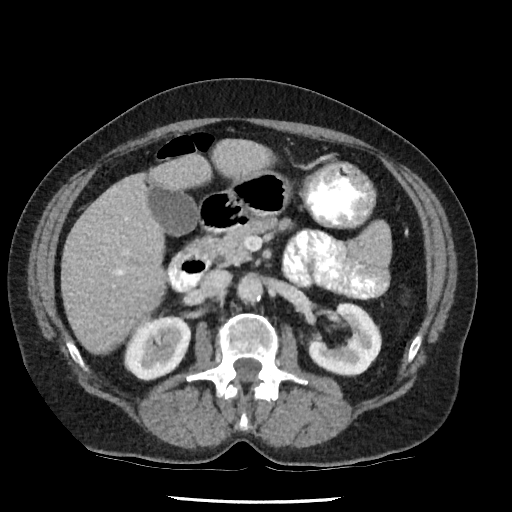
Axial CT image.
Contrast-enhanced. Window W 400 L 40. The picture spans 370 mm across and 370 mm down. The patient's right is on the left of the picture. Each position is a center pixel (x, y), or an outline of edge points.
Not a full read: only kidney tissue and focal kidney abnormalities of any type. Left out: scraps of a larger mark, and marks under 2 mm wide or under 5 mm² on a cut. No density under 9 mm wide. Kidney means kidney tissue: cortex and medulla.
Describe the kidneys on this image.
Right kidney tissue: outline (165, 317) (179, 318) (185, 322) (191, 332) (189, 346) (187, 348) (185, 355) (169, 373) (166, 373) (154, 379) (141, 379) (135, 373) (129, 370) (126, 365) (127, 348) (130, 344) (133, 335) (147, 321) (157, 321) (158, 321) (156, 319) (161, 319), cut through its upper pole. Left kidney tissue: outline (341, 304) (349, 304) (363, 310) (372, 320) (381, 338) (381, 346) (379, 351) (368, 367) (358, 374) (340, 374) (329, 371) (315, 362) (310, 355) (311, 342) (323, 343) (329, 350) (334, 351) (346, 348) (349, 345) (348, 344) (350, 339) (354, 336) (355, 333) (353, 326) (345, 318) (337, 313) (337, 306), cut through its mid portion.
No focal abnormality is recorded in either kidney on this cut.